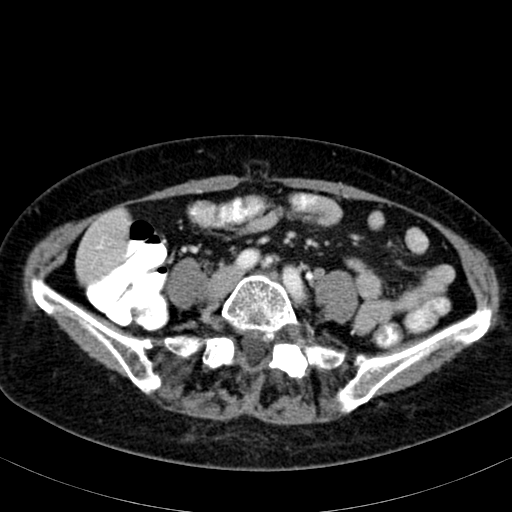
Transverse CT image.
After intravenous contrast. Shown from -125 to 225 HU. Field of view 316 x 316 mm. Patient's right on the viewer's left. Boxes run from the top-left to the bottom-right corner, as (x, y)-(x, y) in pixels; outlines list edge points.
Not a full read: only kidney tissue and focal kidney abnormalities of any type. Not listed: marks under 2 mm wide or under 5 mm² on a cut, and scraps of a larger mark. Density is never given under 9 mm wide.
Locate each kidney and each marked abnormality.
No kidney is on this slice, which lies roughly 5 cm below the level of the kidneys.